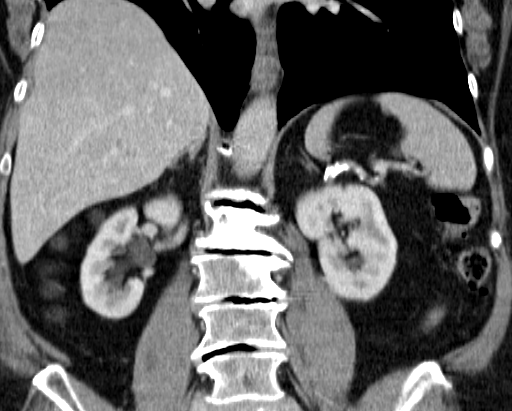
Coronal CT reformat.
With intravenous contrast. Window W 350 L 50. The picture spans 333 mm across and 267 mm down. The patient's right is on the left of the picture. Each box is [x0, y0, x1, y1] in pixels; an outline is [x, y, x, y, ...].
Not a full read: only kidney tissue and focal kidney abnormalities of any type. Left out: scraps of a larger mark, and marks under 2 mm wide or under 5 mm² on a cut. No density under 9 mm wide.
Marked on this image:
Right kidney tissue: in two parts, outline [126, 208, 133, 208, 136, 211, 137, 225, 127, 243, 117, 248, 113, 252, 110, 259, 110, 266, 105, 275, 105, 279, 112, 286, 122, 288, 132, 278, 138, 277, 143, 282, 144, 288, 141, 298, 132, 313, 126, 318, 113, 320, 109, 318, 102, 318, 99, 314, 97, 314, 86, 304, 81, 289, 81, 267, 87, 251, 102, 225, 114, 213] and outline [169, 196, 175, 199, 178, 204, 179, 217, 174, 227, 171, 230, 166, 230, 162, 226, 156, 224, 148, 217, 147, 207, 152, 201, 156, 199, 166, 198]. The left renal parenchyma is at [294, 183, 399, 303].
No focal abnormality is recorded in either kidney on this cut.